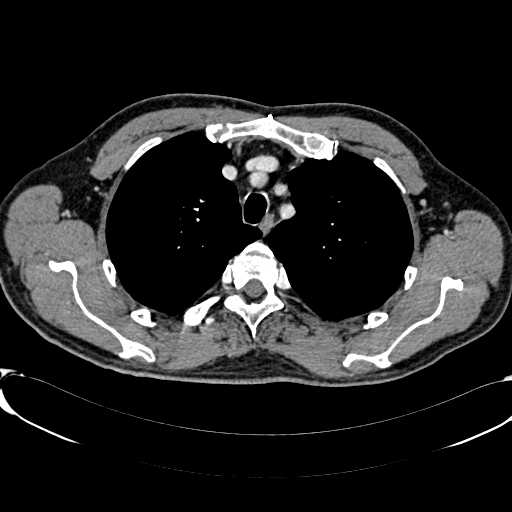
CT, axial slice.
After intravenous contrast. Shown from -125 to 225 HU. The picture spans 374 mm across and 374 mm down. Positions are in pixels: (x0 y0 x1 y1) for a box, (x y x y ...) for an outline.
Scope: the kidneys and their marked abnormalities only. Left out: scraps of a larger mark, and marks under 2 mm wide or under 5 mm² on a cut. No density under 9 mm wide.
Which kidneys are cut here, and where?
No kidney is on this slice, which lies about 21 cm above the level of the kidneys.
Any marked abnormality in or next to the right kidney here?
No.
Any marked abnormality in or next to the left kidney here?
No.